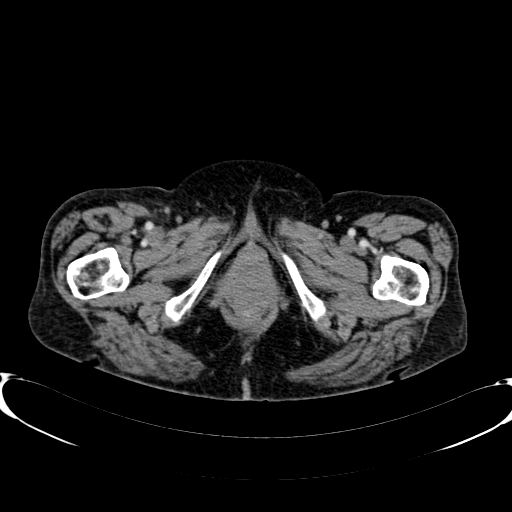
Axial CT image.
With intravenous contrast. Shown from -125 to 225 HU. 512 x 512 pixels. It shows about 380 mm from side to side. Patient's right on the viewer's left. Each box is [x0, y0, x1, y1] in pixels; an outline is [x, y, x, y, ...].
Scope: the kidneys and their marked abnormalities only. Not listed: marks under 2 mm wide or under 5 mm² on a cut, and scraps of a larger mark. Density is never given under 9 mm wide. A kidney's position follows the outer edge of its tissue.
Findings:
The slice lies below the level of the kidney, by about 18 cm; no kidney tissue is cut.